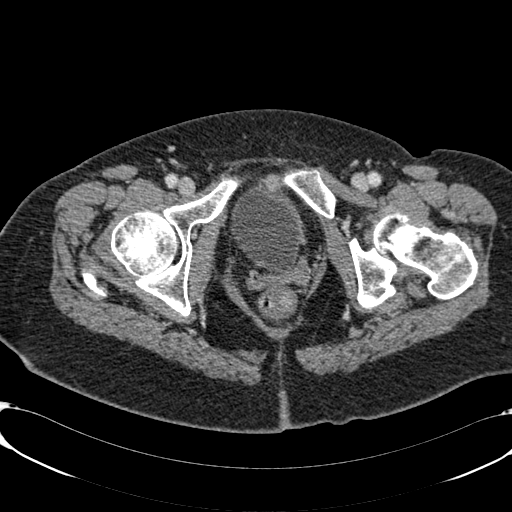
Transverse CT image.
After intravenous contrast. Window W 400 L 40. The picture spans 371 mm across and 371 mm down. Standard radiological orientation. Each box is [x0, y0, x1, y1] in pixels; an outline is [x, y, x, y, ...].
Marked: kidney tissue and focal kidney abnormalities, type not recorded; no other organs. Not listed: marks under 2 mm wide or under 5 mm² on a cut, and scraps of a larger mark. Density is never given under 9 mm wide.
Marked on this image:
No kidney is on this slice, which lies about 18 cm below the level of the kidneys.